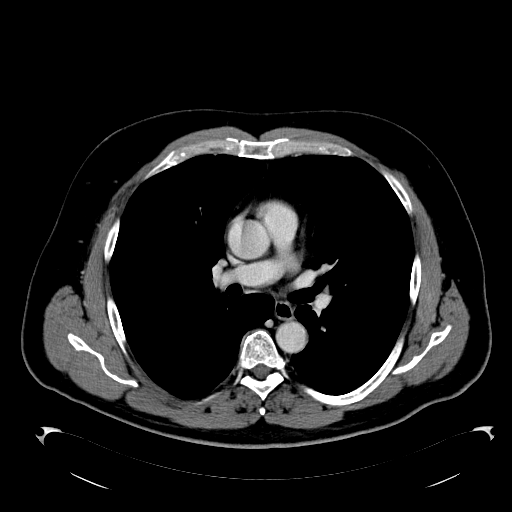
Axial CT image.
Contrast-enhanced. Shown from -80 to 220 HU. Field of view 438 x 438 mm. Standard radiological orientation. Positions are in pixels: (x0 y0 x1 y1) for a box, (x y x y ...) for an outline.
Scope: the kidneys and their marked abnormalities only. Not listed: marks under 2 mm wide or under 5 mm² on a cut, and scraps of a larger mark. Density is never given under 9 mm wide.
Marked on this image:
The slice lies above the level of the kidneys, by roughly 16 cm; no kidney tissue is cut.